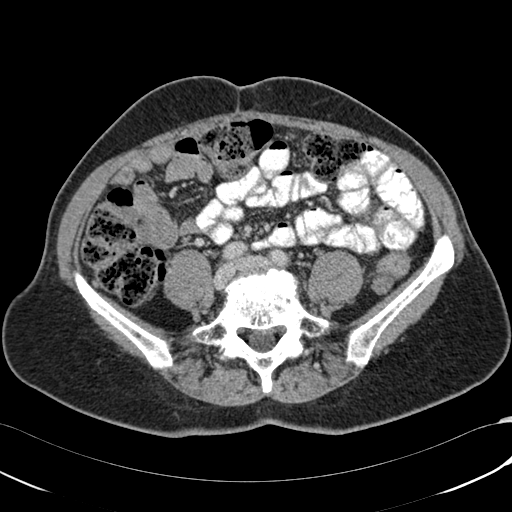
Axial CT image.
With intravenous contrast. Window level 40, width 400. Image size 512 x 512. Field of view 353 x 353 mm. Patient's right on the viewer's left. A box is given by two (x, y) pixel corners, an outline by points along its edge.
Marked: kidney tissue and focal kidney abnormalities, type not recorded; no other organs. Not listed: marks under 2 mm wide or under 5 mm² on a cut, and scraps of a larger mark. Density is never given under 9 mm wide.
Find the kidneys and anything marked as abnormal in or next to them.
The slice lies below the level of the kidneys, by about 3 cm; no kidney tissue is cut.